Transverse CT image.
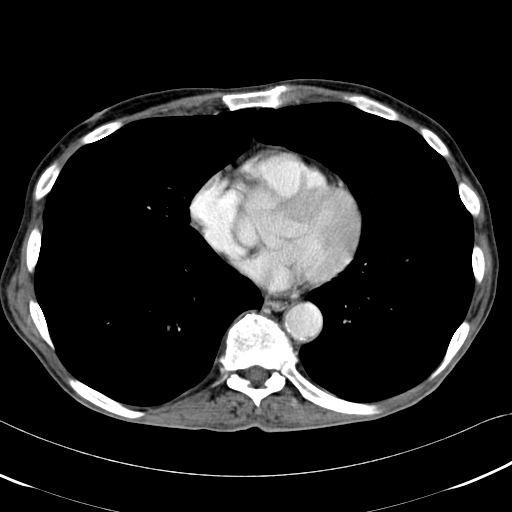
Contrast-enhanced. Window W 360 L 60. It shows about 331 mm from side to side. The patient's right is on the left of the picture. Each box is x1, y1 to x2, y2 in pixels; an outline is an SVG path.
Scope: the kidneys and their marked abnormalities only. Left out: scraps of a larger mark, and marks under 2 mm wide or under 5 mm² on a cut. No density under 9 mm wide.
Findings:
No kidney is on this slice, which lies about 6 cm above the level of the kidneys.